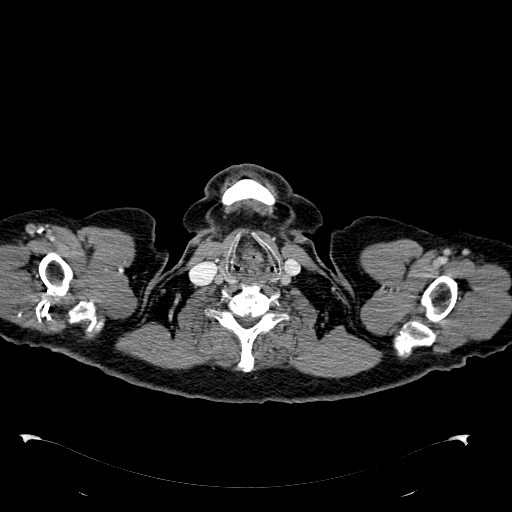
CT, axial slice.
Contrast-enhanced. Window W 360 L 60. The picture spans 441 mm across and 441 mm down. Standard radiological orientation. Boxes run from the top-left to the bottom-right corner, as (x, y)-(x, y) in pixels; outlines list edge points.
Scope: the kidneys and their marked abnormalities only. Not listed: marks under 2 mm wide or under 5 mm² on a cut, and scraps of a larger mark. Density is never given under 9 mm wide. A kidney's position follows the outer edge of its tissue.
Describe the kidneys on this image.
This slice is about 27 cm above the level of the kidneys and shows no kidney.